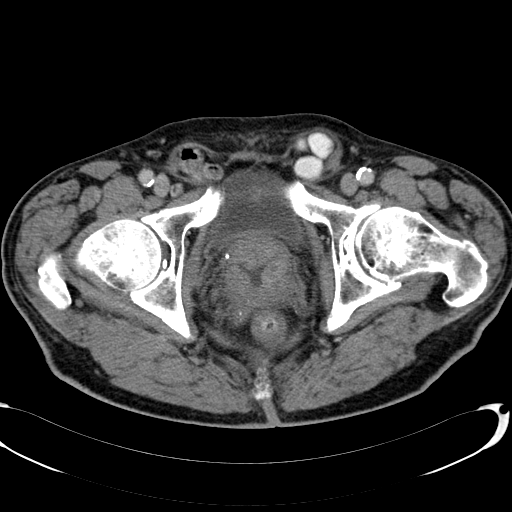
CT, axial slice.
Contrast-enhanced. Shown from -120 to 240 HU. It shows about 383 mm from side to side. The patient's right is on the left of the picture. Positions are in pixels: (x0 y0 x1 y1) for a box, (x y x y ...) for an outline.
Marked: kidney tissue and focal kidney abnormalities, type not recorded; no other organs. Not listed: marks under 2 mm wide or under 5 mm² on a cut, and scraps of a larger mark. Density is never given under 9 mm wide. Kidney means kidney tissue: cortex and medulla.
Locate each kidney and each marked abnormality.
The slice lies below the level of the kidneys, by roughly 11 cm; no kidney tissue is cut.